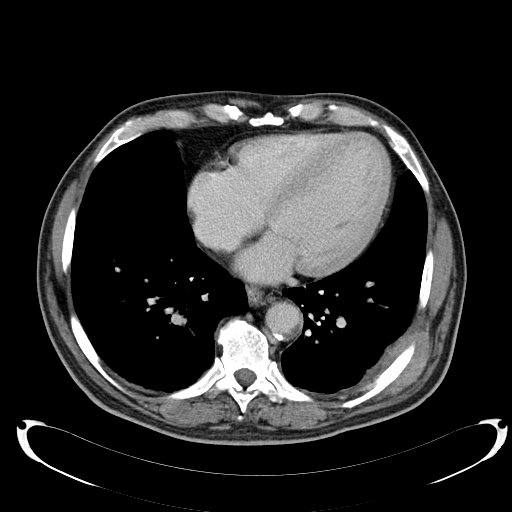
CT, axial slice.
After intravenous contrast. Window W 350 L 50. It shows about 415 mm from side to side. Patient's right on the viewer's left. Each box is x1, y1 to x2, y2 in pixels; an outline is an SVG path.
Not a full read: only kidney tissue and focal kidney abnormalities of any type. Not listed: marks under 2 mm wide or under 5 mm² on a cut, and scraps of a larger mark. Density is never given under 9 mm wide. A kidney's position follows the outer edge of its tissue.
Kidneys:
No kidney is on this slice, which lies roughly 12 cm above the level of the kidneys.